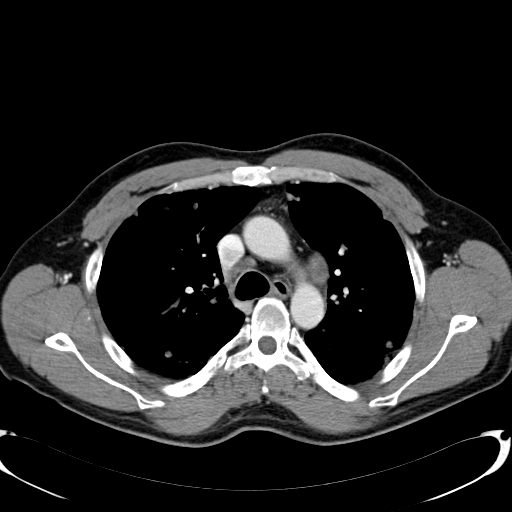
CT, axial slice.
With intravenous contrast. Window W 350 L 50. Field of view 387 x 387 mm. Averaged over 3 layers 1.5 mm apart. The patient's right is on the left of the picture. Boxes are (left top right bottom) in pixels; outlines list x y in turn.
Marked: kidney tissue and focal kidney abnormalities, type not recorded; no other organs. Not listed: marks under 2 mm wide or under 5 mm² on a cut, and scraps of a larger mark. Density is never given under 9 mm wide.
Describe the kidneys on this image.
The slice lies above the level of the kidney, by about 17 cm; no kidney tissue is cut.